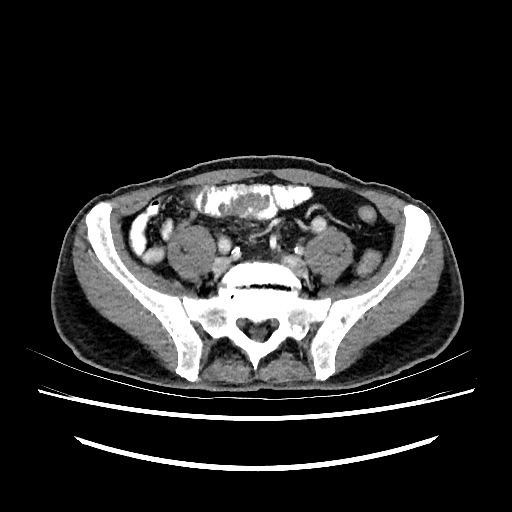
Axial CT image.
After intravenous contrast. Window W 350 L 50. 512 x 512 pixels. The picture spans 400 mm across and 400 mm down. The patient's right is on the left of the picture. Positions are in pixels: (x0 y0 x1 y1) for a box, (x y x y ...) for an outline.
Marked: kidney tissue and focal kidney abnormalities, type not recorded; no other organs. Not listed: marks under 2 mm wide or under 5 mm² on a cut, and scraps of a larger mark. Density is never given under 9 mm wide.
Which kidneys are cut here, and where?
No kidney is on this slice, which lies roughly 7 cm below the level of the kidneys.
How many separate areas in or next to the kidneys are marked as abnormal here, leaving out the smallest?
None.